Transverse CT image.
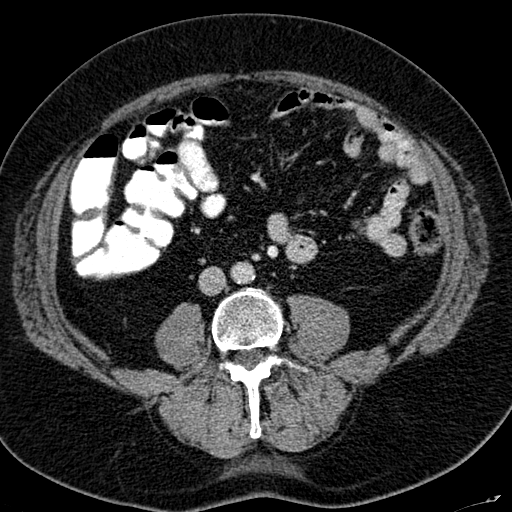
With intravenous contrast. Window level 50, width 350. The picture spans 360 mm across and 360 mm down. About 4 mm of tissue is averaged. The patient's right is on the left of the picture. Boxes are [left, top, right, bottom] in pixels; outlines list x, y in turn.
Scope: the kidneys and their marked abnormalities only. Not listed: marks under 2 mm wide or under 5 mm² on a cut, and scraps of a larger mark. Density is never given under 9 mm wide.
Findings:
This slice is less than 3 cm below the level of the kidneys and shows no kidney.